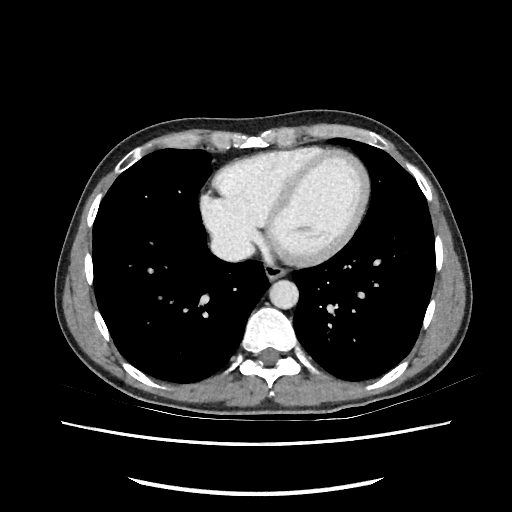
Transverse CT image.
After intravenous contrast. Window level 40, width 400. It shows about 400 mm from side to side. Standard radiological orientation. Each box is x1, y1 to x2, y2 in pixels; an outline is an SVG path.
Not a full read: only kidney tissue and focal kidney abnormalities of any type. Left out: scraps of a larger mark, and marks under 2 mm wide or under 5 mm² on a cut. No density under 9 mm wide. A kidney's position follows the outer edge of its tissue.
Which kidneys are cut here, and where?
The slice lies above the level of the kidneys, by about 9 cm; no kidney tissue is cut.
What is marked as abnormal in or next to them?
None.